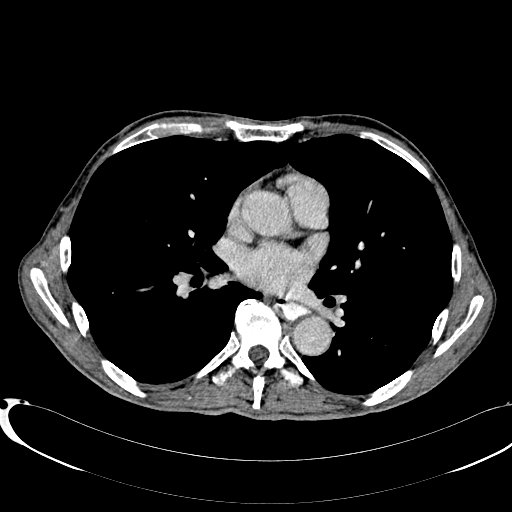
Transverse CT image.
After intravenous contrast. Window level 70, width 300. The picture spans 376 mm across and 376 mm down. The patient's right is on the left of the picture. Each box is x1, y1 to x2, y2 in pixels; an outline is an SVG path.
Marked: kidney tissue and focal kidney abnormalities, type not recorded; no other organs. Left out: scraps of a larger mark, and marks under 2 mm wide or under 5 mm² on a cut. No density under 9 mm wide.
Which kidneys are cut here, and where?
This slice is about 11 cm above the level of the kidneys and shows no kidney.
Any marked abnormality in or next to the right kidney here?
No.
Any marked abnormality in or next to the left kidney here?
No.